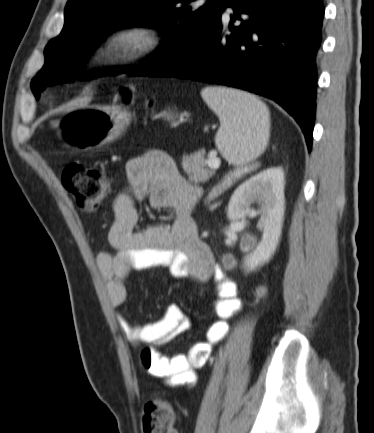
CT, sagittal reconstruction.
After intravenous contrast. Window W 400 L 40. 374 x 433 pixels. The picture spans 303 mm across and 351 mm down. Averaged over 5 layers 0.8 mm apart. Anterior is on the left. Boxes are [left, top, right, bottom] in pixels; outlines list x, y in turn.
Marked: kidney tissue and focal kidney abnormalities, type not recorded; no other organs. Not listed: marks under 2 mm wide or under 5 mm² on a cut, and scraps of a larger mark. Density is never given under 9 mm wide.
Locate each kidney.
Left kidney tissue: outline [271, 167, 281, 167, 284, 172, 284, 215, 281, 236, 275, 253, 272, 255, 272, 257, 264, 265, 247, 272, 244, 267, 245, 256, 256, 247, 262, 237, 261, 215, 259, 208, 255, 204, 254, 205, 244, 218, 237, 221, 230, 221, 228, 219, 227, 210, 231, 197, 240, 185, 242, 185, 245, 181, 256, 174, 259, 174, 263, 170, 266, 170].
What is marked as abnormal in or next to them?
17 mm lesion in the left renal pelvis, at [238, 234, 256, 255]; about 55 HU inside, lower than the kidney tissue beside it (about 110 HU).